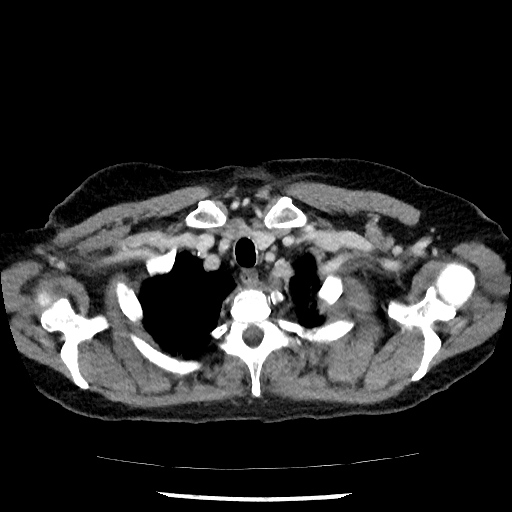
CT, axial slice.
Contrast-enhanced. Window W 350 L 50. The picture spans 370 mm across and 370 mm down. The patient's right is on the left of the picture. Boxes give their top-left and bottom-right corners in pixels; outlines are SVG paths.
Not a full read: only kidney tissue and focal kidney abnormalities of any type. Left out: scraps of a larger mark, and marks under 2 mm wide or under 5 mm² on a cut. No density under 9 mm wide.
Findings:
No kidney is on this slice, which lies roughly 25 cm above the level of the kidneys.